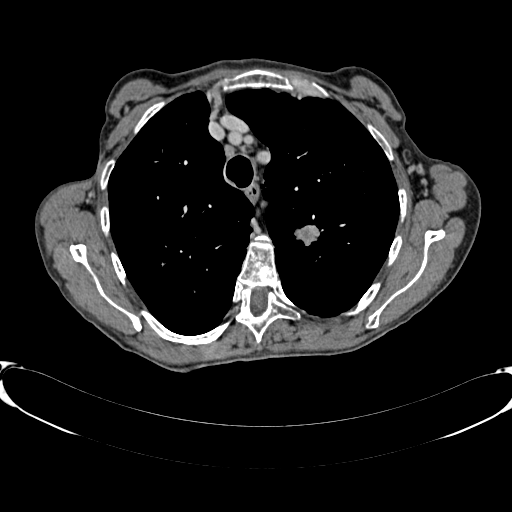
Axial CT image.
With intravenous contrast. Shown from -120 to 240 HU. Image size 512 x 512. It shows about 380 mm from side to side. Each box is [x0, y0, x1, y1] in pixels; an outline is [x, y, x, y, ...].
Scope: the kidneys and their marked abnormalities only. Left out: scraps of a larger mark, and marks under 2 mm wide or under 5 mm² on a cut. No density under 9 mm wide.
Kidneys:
No kidney is on this slice, which lies roughly 17 cm above the level of the kidneys.